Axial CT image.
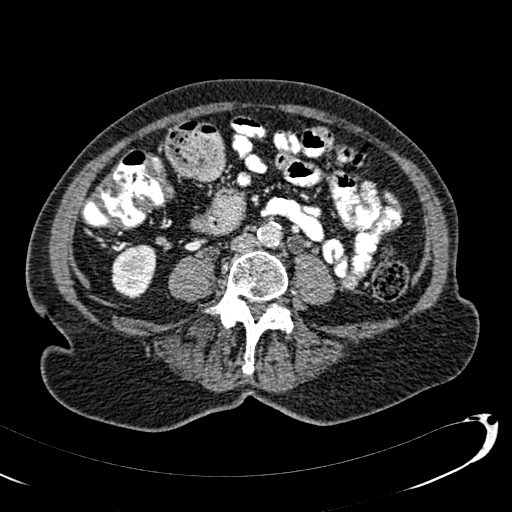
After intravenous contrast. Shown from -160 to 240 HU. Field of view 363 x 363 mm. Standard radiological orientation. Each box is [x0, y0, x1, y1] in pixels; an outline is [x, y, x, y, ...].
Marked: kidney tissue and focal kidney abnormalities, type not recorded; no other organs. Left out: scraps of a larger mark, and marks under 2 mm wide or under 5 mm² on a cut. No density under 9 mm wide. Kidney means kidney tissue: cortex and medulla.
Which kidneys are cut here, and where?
Right kidney tissue: outline [142, 244, 151, 245, 154, 248, 155, 254, 157, 255, 157, 264, 155, 265, 154, 276, 152, 277, 151, 284, 148, 287, 147, 292, 143, 293, 138, 298, 130, 298, 129, 296, 123, 295, 122, 293, 118, 292, 116, 287, 114, 286, 114, 262, 124, 251], at the level of its lower pole. The left kidney is not seen on this cut.
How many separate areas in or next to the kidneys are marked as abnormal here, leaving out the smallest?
None.
No focal abnormality is marked in the right kidney on this image.